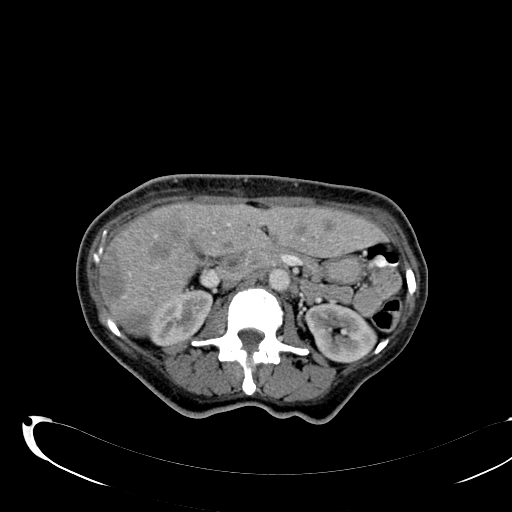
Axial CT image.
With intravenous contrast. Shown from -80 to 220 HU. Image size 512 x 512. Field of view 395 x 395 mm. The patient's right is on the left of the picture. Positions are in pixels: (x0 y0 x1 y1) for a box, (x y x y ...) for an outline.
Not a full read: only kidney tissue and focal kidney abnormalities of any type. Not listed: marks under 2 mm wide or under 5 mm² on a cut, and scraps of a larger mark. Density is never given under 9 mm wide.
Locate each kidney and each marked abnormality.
Right kidney tissue: outline (198 291 208 293 212 296 211 308 206 316 205 321 200 328 190 335 187 339 178 344 156 344 152 340 152 327 154 319 160 310 174 298 185 293). Left kidney tissue: outline (322 305 340 305 346 307 359 315 370 327 375 335 375 344 361 360 355 362 338 362 330 359 319 349 316 344 316 339 314 337 313 332 308 324 307 314 314 307).
No focal abnormality is recorded in either kidney on this cut.